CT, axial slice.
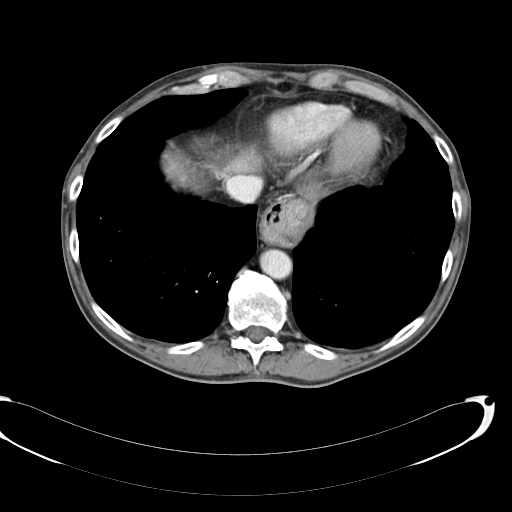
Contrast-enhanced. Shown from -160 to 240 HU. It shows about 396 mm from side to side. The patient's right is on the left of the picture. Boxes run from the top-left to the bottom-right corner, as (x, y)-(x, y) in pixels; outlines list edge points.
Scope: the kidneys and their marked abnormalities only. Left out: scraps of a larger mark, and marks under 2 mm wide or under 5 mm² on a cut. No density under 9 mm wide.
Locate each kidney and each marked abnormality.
This slice is about 4 cm above the level of the kidney and shows no kidney.